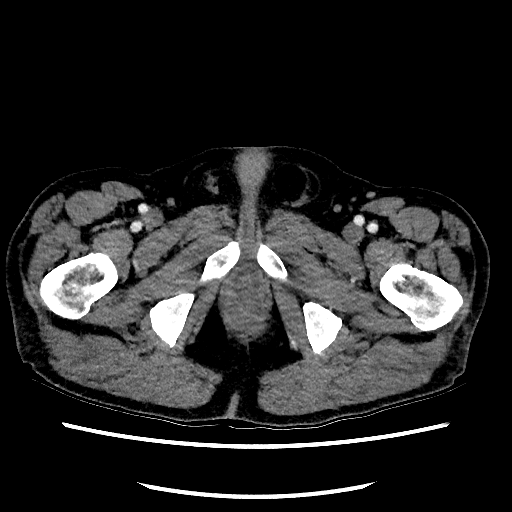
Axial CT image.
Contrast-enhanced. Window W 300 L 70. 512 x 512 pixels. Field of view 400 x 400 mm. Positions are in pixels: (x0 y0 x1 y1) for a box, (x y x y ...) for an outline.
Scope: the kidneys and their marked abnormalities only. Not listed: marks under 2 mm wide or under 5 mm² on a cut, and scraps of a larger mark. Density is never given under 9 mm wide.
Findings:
The slice lies below the level of the kidneys, by about 22 cm; no kidney tissue is cut.